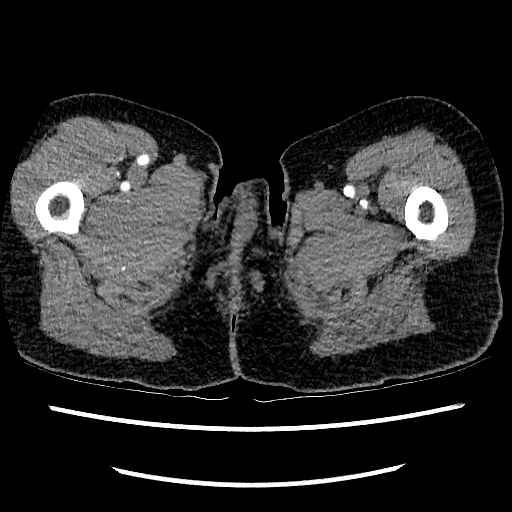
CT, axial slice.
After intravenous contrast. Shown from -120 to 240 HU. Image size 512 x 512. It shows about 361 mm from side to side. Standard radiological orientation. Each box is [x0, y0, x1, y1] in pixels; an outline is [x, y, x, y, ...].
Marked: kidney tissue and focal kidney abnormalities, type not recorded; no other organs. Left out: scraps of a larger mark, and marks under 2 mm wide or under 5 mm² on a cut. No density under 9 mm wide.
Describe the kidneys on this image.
The slice lies below the level of the kidneys, by about 21 cm; no kidney tissue is cut.